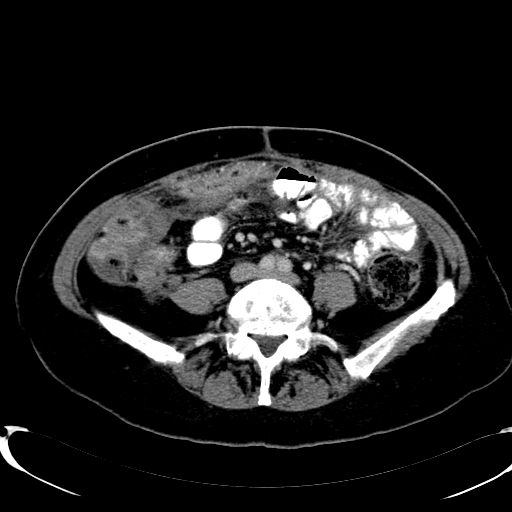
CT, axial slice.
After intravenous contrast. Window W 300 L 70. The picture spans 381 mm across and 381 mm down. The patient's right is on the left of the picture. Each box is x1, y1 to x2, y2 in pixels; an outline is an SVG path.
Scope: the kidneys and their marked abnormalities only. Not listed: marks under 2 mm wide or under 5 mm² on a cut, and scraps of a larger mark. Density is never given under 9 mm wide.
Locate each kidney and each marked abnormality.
The slice lies below the level of the kidneys, by less than 3 cm; no kidney tissue is cut.